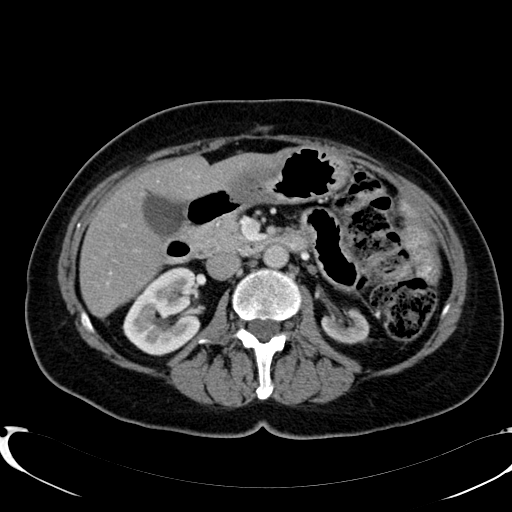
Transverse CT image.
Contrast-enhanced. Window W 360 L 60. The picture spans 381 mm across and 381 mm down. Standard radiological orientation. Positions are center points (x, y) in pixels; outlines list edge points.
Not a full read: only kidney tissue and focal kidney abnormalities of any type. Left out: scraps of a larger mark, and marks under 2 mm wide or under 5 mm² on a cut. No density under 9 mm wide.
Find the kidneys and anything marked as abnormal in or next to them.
Right kidney tissue: outline (180, 267) (183, 267) (184, 269) (191, 270) (195, 274) (195, 286) (192, 289) (191, 293) (188, 295) (188, 305) (185, 304) (180, 312) (172, 314) (171, 316) (166, 317) (157, 312) (155, 315) (155, 322) (161, 325) (162, 327) (170, 327) (184, 313) (191, 312) (192, 315) (198, 318) (199, 320) (199, 331) (191, 340) (182, 345) (176, 351) (165, 353) (161, 356) (151, 355) (150, 353) (141, 351) (136, 345) (134, 345) (128, 339) (128, 337) (125, 335) (125, 332) (123, 332) (124, 320) (128, 315) (129, 310) (134, 302) (153, 281) (155, 281) (157, 278) (167, 273) (168, 271) (173, 269) (179, 269), cut through its mid portion. Left kidney tissue: outline (354, 308) (359, 310) (366, 317) (367, 322) (370, 325) (370, 332) (368, 333) (368, 337) (366, 340) (356, 344) (341, 343) (340, 341) (337, 341) (332, 337) (328, 336) (324, 332) (323, 328) (321, 327) (322, 318) (324, 317) (336, 317) (338, 320) (341, 320) (341, 324) (344, 327) (346, 328) (348, 327) (352, 323) (352, 321) (347, 316) (347, 312) (349, 309).
No focal abnormality is marked in either kidney on this image.